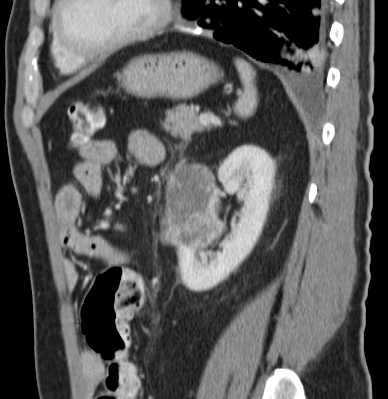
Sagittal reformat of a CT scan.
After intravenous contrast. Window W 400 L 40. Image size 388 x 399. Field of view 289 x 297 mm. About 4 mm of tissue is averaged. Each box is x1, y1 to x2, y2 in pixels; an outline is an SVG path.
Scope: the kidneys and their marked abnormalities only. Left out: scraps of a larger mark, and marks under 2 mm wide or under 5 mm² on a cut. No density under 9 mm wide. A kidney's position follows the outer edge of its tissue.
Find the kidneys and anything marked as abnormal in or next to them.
Left kidney tissue: outline M249 144L256 145L263 149L273 160L275 165L274 180L267 219L262 225L260 238L247 256L222 282L207 290L194 291L184 283L181 277L180 259L177 250H196L199 252H205L211 258L220 251L222 249V246L228 242L229 239L233 236L232 234L235 230L237 221L240 216V209L245 206L243 203L238 201L234 195L226 191L219 178V168L232 151L240 145Z.
68 by 52 mm focal lesion of the left kidney, anterior part, outline M179 161L197 163L208 167L213 174L215 179V185L218 189L212 193L215 200L221 202L218 207V212L222 221L223 229L206 249L180 250L163 242L160 238L161 232L163 230L161 222L167 208L166 200L164 197L167 186V174L174 168L176 163Z; mean about 60 HU, darker than the nearby kidney tissue (about 130 HU).